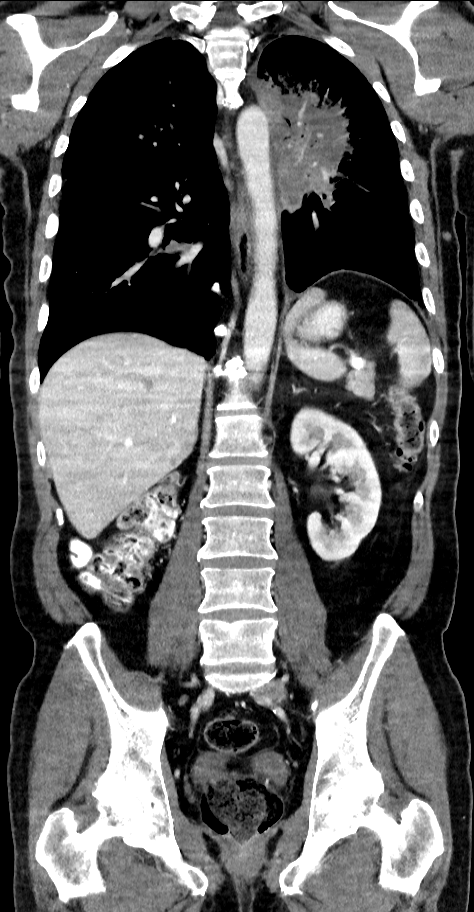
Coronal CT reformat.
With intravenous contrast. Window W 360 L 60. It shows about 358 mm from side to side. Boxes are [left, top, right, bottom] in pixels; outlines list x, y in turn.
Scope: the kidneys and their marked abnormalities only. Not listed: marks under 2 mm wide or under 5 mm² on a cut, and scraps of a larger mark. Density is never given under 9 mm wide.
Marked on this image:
The right kidney is absent. The left renal parenchyma is at [289, 408, 383, 563].